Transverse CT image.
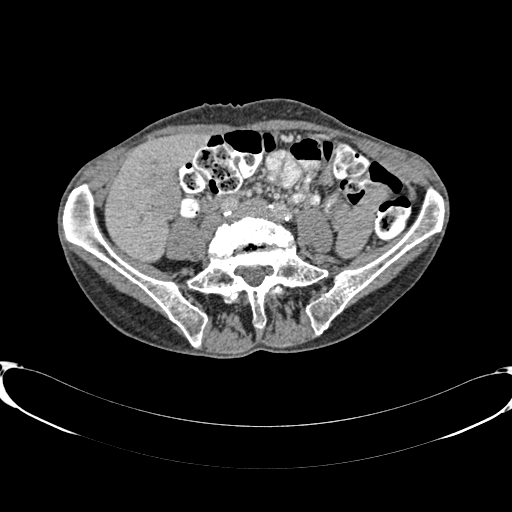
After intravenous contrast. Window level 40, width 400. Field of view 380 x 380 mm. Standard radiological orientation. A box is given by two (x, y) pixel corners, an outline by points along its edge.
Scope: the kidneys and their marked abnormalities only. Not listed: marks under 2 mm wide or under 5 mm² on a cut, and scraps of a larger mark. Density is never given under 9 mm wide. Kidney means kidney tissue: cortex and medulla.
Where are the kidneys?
No kidney is on this slice, which lies about 3 cm below the level of the kidneys.
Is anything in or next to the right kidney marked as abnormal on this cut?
No.
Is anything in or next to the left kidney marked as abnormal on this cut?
No.